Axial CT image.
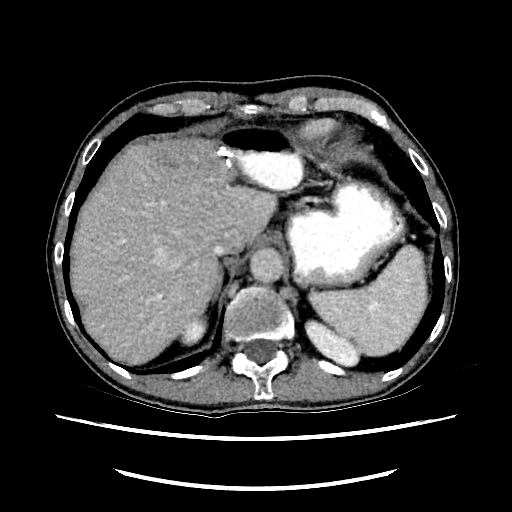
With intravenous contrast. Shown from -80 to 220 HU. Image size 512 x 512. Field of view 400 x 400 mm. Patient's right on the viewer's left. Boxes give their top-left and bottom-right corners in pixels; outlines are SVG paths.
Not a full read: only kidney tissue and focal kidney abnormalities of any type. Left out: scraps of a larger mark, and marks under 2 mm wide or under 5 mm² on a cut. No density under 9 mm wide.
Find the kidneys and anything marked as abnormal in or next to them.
Right kidney tissue: x1=182 y1=321 x2=207 y2=345; the slice crosses its upper pole. Left kidney x1=303 y1=320 x2=360 y2=369; the slice crosses its upper pole.
No lesion is recorded in either kidney on this cut.